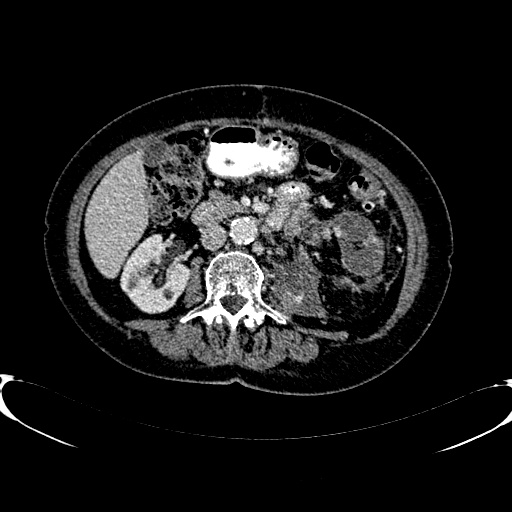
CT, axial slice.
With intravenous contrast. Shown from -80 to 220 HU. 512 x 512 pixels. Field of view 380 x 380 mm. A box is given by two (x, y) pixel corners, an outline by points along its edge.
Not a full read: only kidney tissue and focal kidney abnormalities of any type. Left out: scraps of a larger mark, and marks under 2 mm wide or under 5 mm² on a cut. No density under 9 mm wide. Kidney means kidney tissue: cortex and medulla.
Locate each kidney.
The right renal parenchyma is at (119, 232)-(192, 316), at the level of its middle third. The left kidney is absent.
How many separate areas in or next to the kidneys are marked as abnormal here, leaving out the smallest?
Two.
Right renal abnormality, at (127, 280)-(138, 291); seen only at its margin on this cut.
The right kidney has an abnormality of 8 x 7 mm, posteromedial part, at (163, 288)-(174, 301).